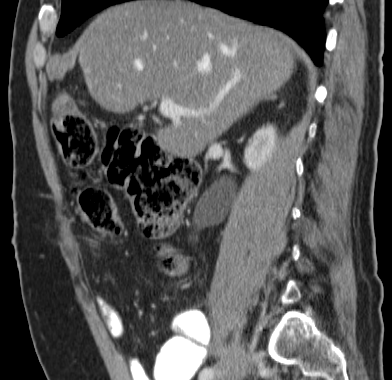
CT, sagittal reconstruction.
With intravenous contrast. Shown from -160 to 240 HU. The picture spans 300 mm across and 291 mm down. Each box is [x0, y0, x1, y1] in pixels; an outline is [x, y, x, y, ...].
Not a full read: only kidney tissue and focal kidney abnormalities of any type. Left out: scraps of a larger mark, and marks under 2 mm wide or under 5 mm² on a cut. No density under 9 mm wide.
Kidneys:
Right kidney [243, 123, 278, 172].
The right kidney shows no marked lesion here.